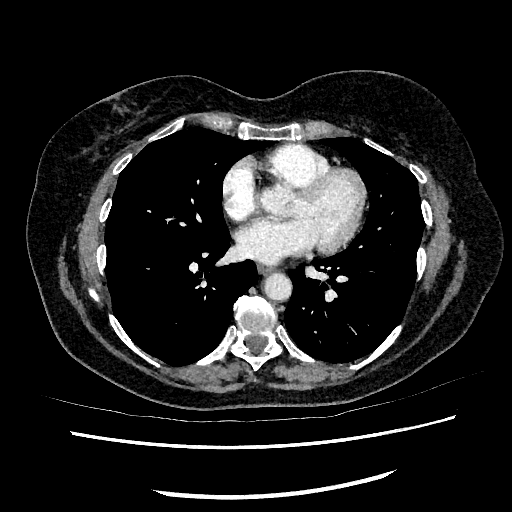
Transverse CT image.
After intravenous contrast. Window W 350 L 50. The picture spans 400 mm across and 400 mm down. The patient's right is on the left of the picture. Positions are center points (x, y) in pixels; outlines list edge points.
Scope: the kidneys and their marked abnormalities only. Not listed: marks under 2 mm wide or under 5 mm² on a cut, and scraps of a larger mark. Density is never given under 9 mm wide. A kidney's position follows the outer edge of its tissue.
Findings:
This slice is about 9 cm above the level of the kidneys and shows no kidney.